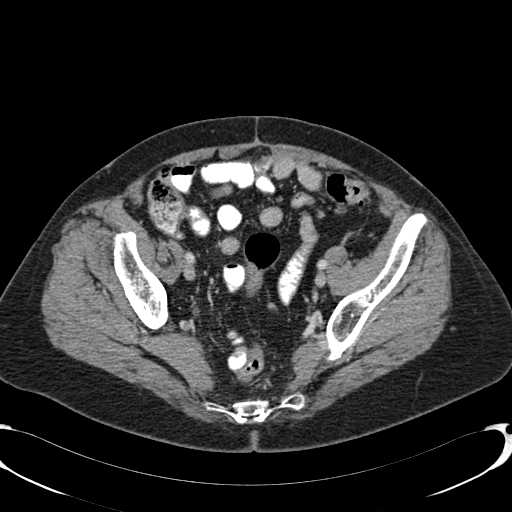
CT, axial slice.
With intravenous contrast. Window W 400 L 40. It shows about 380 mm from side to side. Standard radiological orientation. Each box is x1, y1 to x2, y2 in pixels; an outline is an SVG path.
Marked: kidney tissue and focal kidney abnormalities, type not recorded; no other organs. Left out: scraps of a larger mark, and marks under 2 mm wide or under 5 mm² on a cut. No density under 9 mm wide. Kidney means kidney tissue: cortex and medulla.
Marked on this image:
The slice lies below the level of the kidneys, by about 10 cm; no kidney tissue is cut.